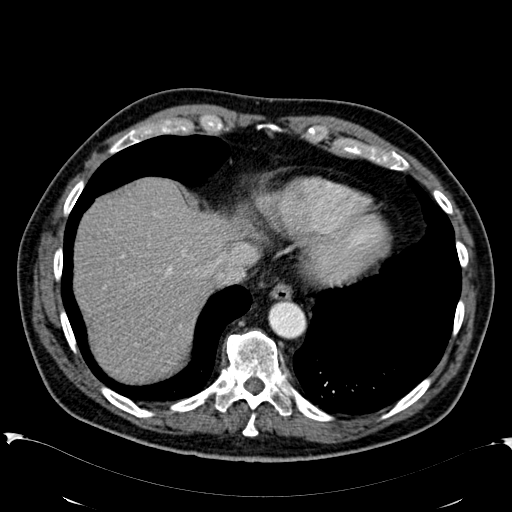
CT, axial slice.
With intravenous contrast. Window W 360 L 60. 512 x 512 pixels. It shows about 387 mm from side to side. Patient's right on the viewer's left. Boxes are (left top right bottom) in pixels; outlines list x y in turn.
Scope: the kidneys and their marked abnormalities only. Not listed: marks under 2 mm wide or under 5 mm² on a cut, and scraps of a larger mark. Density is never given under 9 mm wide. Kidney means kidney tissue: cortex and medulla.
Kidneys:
No kidney is on this slice, which lies roughly 4 cm above the level of the kidneys.